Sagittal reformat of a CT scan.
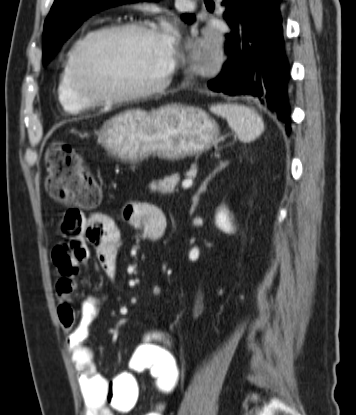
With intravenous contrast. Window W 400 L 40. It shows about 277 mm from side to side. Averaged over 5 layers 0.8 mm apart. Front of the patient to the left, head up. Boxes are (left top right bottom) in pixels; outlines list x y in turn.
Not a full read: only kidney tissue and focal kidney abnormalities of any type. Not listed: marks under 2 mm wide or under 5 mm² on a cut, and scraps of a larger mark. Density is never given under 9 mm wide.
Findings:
Left kidney tissue: outline (221 206 226 207 231 215 231 220 233 222 234 233 225 233 219 229 215 223 215 215 217 209).